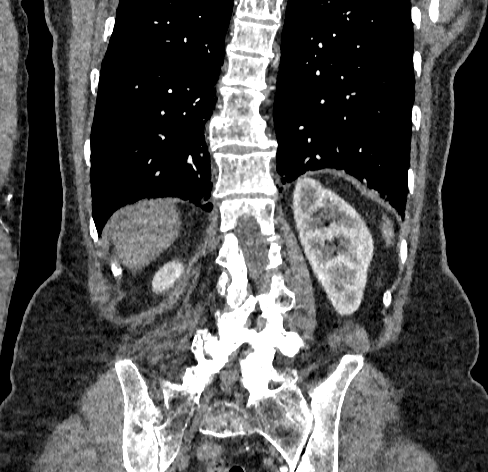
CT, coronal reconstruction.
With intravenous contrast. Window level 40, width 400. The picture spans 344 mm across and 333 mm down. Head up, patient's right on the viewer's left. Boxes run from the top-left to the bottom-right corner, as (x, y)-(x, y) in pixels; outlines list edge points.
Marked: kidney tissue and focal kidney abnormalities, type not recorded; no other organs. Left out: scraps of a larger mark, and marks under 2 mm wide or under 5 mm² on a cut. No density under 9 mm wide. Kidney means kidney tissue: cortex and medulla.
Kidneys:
Right kidney tissue: (150, 259)-(184, 294). The left renal parenchyma is at (291, 176)-(375, 315).
No focal lesion is recorded in either kidney on this cut.